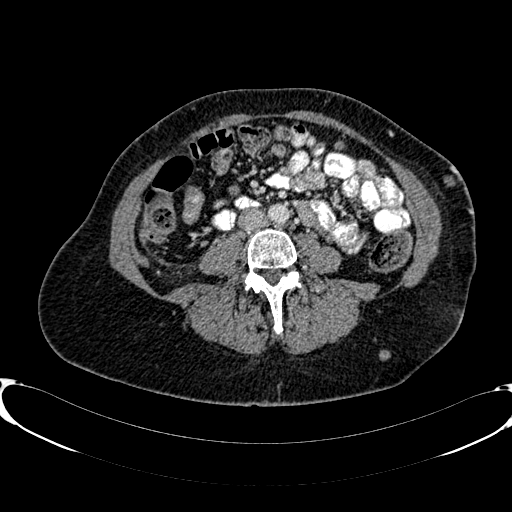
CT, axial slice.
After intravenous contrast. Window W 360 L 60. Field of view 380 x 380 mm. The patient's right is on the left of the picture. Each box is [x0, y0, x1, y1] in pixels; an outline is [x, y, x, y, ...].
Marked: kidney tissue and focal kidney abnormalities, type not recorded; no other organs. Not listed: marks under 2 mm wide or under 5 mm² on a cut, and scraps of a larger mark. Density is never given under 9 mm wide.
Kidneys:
No kidney is on this slice, which lies less than 3 cm below the level of the kidneys.